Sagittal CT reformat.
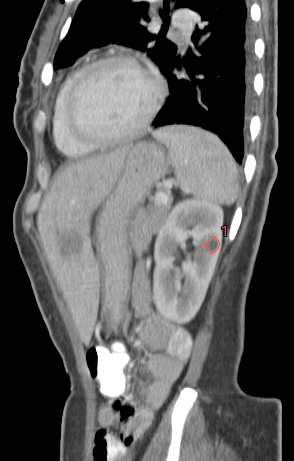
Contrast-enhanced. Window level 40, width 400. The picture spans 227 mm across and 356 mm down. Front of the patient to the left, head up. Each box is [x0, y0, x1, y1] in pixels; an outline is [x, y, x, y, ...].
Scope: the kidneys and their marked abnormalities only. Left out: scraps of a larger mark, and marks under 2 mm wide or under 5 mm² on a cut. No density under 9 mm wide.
Left kidney [151, 198, 225, 326].
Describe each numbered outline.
1. Focal abnormality of the left kidney, posterior middle third, 11 x 9 mm.